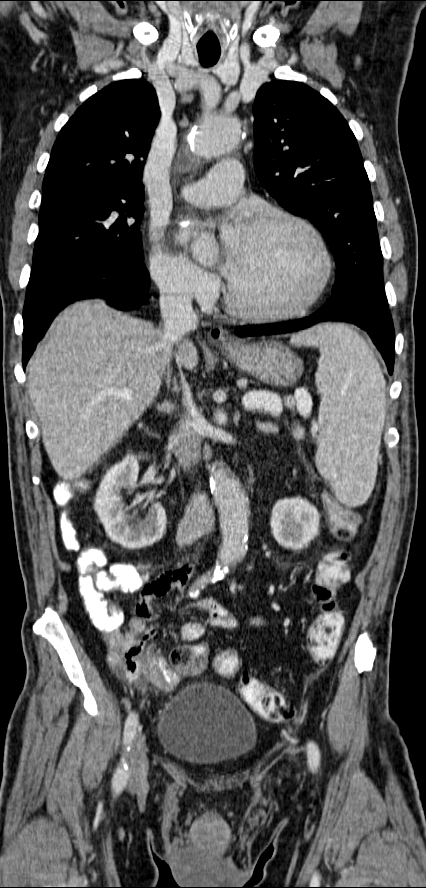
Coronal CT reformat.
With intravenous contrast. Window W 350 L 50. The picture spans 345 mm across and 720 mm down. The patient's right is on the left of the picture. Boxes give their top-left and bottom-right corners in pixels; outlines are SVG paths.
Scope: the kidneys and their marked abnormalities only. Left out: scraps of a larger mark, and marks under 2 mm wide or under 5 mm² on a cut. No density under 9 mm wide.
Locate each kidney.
Right kidney tissue: outline M127 455H135L137 457L139 461V477L137 490H128L123 494L128 514L127 515L132 516L134 518H142L147 511L149 505H161L166 511L167 519L165 533L152 544L144 548H139L137 550H129L127 548H124L114 540L107 537L105 529L98 515L95 512V498L101 481L107 474L108 470Z. Left kidney tissue: outline M282 498H304L319 511V533L317 534L316 538L310 543L309 546L304 550H286L273 537L271 527L272 509L276 503Z.
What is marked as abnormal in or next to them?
No lesion is recorded in the left kidney on this cut.